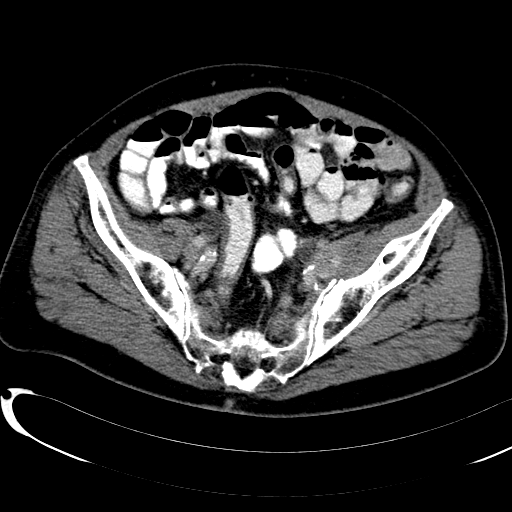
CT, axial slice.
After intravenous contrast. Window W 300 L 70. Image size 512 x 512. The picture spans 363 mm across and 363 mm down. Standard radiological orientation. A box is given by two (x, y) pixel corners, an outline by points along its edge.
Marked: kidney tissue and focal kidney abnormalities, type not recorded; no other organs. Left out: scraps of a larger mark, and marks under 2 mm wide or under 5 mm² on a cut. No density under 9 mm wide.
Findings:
This slice is about 6 cm below the level of the kidneys and shows no kidney.